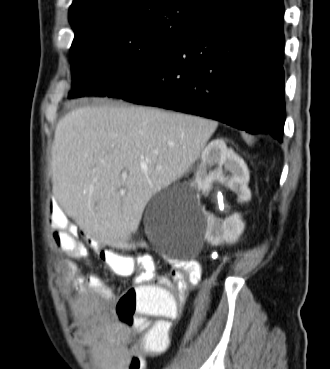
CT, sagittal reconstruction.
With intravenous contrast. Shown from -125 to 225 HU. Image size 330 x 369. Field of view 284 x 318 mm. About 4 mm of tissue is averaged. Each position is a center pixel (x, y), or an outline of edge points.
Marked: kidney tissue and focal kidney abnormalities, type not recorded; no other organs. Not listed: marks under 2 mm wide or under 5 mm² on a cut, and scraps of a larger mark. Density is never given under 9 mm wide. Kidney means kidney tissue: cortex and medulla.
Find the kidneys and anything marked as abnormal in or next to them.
Right kidney tissue: in two parts, outline (219, 138) (226, 138) (230, 140) (228, 146) (234, 148) (243, 157) (249, 169) (248, 185) (252, 195) (247, 202) (241, 203) (238, 195) (234, 193) (226, 183) (216, 179) (215, 179) (212, 182) (208, 190) (202, 197) (197, 195) (196, 189) (191, 186) (191, 183) (195, 180) (194, 177) (201, 162) (200, 156) (203, 150) (210, 141) and outline (201, 208) (209, 211) (215, 218) (223, 219) (231, 215) (239, 214) (242, 217) (244, 228) (238, 240) (228, 244) (218, 245) (212, 244) (207, 241) (203, 243) (206, 229) (205, 217) (206, 215).
Lesion of the right kidney, 73 by 56 mm, outline (188, 178) (194, 178) (195, 181) (190, 185) (196, 188) (197, 193) (200, 195) (198, 199) (200, 202) (201, 209) (206, 214) (206, 230) (203, 245) (199, 254) (193, 260) (183, 262) (167, 259) (155, 251) (144, 232) (143, 214) (149, 199) (155, 193) (171, 183) (184, 181); attenuation near 15 HU, close to water in density, hypodense to the adjacent parenchyma (95 HU).